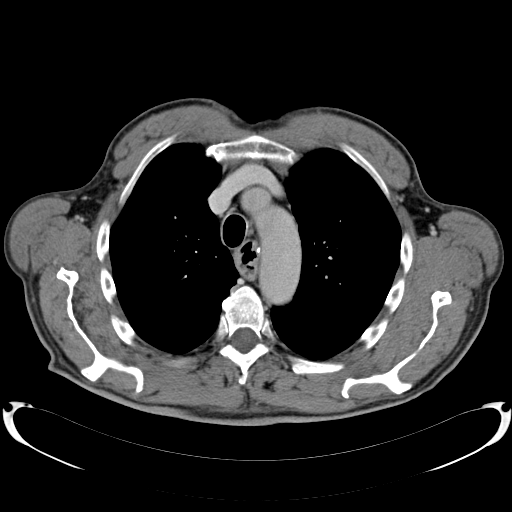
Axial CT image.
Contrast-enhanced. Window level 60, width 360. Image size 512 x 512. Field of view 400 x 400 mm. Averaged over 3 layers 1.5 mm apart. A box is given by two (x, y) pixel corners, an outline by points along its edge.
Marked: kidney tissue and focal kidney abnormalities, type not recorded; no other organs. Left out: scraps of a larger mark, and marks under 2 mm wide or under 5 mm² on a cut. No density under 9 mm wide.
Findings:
No kidney is on this slice, which lies roughly 15 cm above the level of the kidneys.